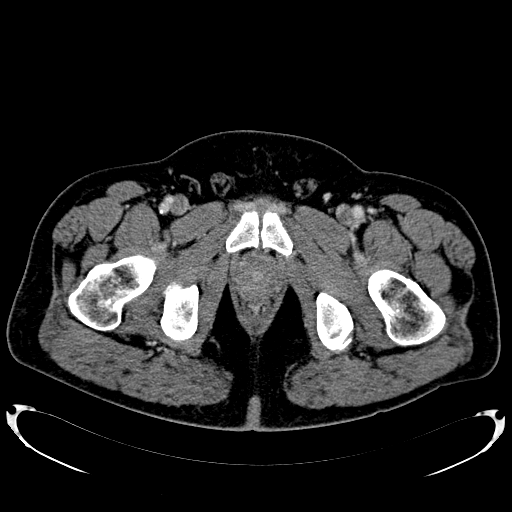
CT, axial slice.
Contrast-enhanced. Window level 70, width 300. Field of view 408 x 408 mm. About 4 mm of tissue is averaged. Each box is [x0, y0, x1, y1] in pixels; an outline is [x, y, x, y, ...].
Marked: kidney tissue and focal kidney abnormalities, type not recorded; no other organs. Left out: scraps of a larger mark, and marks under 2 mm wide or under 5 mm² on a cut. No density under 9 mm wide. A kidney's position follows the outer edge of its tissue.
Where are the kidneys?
This slice is about 17 cm below the level of the kidneys and shows no kidney.
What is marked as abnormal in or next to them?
None.